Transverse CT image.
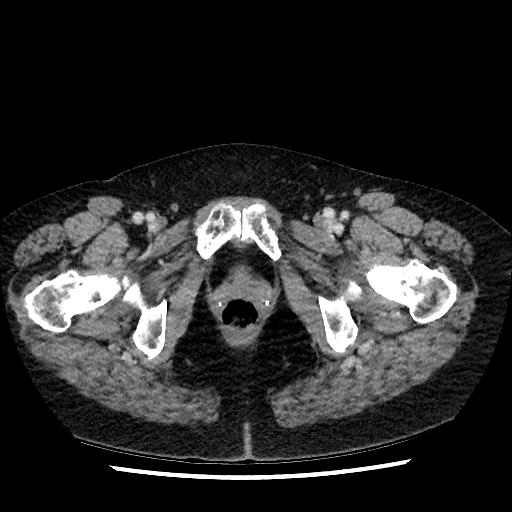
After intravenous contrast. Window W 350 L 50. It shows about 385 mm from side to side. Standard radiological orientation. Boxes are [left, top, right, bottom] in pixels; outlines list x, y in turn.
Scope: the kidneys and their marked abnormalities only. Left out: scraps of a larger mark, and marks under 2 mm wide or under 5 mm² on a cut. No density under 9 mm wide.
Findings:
This slice is roughly 21 cm below the level of the kidneys and shows no kidney.